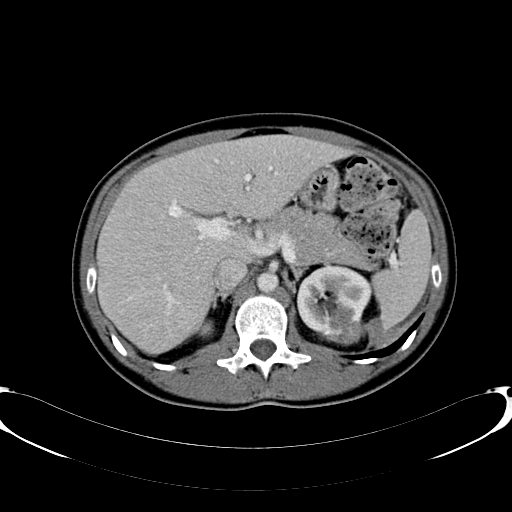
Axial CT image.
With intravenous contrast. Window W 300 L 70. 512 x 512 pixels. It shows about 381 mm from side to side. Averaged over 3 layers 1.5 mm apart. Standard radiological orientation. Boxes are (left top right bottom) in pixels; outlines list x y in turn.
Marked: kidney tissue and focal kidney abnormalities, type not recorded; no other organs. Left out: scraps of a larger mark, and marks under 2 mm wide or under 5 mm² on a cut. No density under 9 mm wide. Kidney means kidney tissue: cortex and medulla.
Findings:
Right kidney (199 321 213 336). Left kidney tissue: outline (326 267 344 267 360 274 369 285 370 289 370 298 361 314 360 323 356 321 351 323 350 326 346 326 342 330 342 332 331 334 328 338 320 334 317 334 304 322 300 315 297 303 300 287 305 279 314 272).
The left kidney has an abnormality of 62 by 22 mm, posterolateral part, outline (373 319 380 320 382 328 385 331 396 325 398 327 400 327 405 325 406 323 411 323 392 342 380 347 371 344 369 337 370 336 367 333 362 334 358 342 349 345 340 344 335 341 329 340 328 337 330 334 341 332 343 331 342 329 345 326 349 326 350 323 357 321 360 324 360 327 362 328 365 327); average density 65 HU.
No abnormality is recorded in the right kidney on this cut.